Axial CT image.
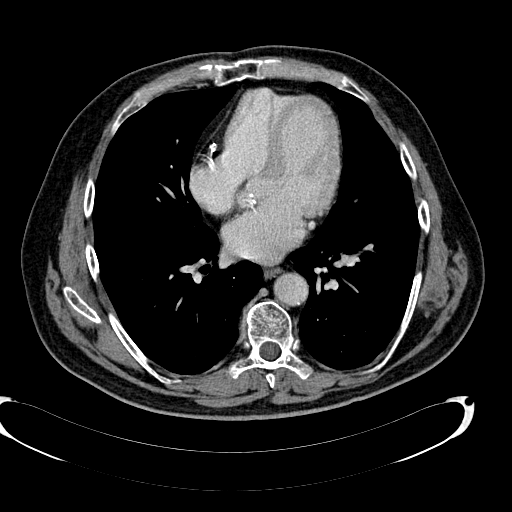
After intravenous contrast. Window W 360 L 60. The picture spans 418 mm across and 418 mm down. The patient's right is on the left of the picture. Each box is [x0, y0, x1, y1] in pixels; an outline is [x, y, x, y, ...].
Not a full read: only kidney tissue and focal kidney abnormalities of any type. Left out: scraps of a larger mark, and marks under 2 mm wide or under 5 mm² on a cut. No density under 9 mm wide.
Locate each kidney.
The slice lies above the level of the kidneys, by about 12 cm; no kidney tissue is cut.
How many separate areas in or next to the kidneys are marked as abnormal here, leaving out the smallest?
None.